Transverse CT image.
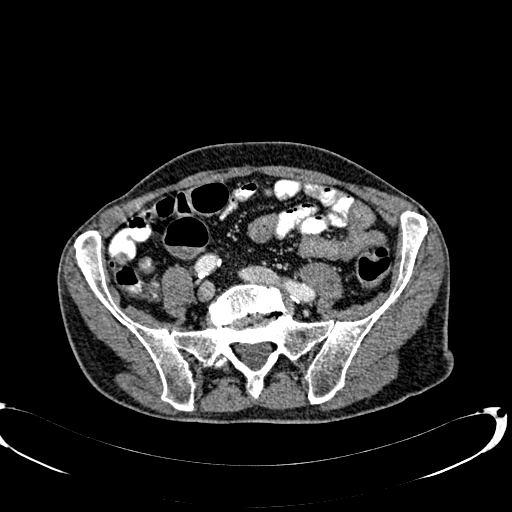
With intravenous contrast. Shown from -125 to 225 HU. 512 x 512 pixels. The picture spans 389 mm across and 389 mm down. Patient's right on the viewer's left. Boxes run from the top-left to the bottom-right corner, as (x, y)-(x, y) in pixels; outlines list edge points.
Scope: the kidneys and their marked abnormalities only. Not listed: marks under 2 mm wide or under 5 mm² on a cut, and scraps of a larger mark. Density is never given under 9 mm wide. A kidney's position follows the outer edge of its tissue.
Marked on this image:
The slice lies below the level of the kidney, by roughly 6 cm; no kidney tissue is cut.